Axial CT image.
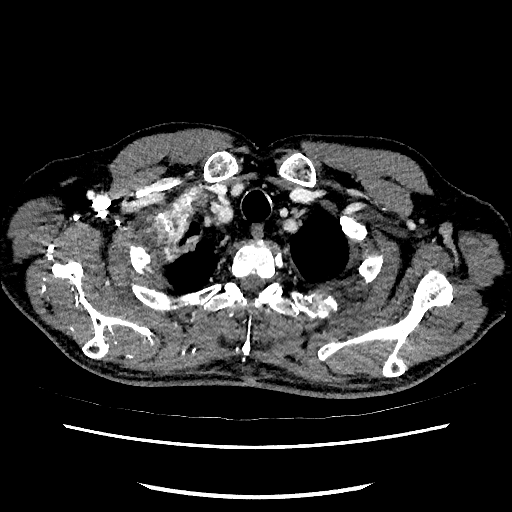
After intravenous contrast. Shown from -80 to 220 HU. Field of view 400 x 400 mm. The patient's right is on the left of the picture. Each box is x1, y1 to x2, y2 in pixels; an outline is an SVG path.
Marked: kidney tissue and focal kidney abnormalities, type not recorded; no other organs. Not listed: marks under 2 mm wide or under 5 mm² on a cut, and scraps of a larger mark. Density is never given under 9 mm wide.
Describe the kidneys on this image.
No kidney is on this slice, which lies roughly 23 cm above the level of the kidneys.